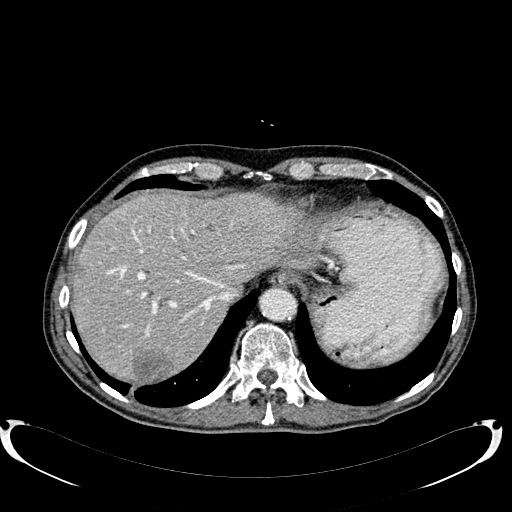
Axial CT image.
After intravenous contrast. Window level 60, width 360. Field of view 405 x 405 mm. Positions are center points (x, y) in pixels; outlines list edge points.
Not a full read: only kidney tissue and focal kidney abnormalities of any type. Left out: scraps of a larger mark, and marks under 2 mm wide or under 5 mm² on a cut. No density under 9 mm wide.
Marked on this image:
The slice lies above the level of the kidney, by roughly 6 cm; no kidney tissue is cut.